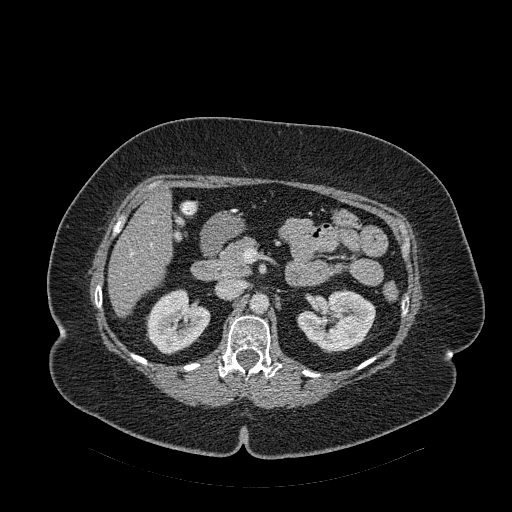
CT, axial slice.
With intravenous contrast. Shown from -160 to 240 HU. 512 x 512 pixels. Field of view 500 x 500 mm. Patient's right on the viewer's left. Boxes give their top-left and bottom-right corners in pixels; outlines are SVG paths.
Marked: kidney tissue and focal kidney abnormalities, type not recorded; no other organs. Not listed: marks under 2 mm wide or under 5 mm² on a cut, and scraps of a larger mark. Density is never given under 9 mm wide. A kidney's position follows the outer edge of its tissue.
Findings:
Right kidney x1=147 y1=289 x2=212 y2=355. The left renal parenchyma is at x1=296 y1=290 x2=377 y2=353; the slice crosses its mid portion.
No focal abnormality is recorded in either kidney on this cut.